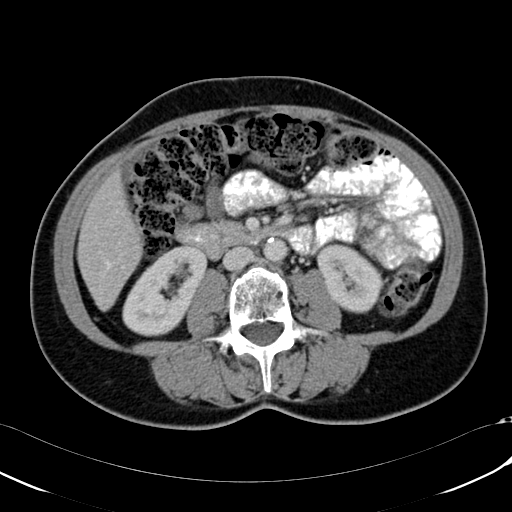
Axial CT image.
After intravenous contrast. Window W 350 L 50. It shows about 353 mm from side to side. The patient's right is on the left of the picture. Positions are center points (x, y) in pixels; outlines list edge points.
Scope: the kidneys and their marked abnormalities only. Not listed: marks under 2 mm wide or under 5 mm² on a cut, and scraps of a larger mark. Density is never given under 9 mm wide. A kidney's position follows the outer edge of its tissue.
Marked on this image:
Right kidney tissue: outline (179, 247) (195, 248) (201, 251) (207, 258) (206, 271) (204, 271) (204, 275) (198, 283) (190, 299) (190, 304) (186, 309) (183, 317) (174, 327) (158, 335) (147, 335) (129, 328) (123, 319) (123, 308) (134, 286) (163, 255) (173, 250) (174, 248); the slice crosses its lower third. Left kidney tissue: outline (336, 245) (346, 246) (355, 250) (378, 272) (381, 278) (382, 284) (379, 294) (369, 311) (365, 313) (357, 313) (339, 305) (334, 300) (320, 270) (318, 264) (318, 254) (322, 250); the slice crosses its lower third.
No focal abnormality is marked in either kidney on this image.